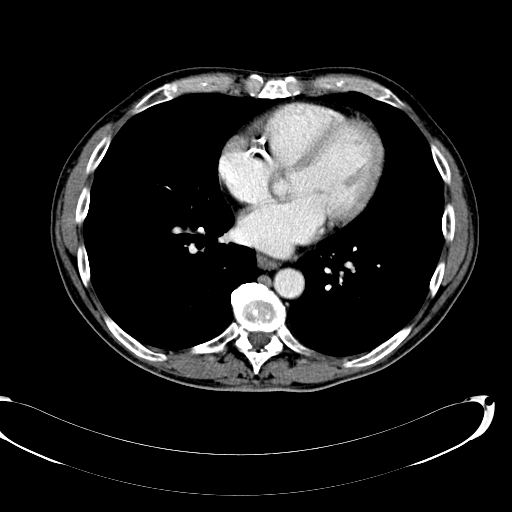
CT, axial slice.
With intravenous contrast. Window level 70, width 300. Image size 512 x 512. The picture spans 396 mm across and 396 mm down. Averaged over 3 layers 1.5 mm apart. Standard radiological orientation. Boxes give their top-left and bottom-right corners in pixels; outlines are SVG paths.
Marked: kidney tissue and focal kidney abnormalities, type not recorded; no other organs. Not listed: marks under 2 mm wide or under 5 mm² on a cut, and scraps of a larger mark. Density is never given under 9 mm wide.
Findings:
The slice lies above the level of the kidney, by about 9 cm; no kidney tissue is cut.